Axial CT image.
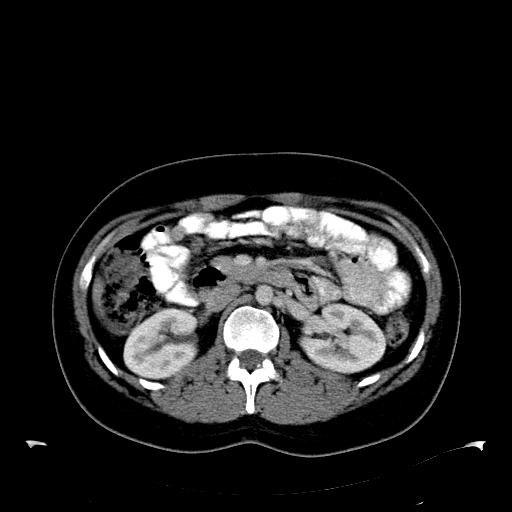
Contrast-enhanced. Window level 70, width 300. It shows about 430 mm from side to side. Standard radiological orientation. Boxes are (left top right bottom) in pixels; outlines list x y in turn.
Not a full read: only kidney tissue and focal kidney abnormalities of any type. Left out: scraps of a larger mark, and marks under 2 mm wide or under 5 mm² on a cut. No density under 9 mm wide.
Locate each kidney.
The right renal parenchyma is at (121 306 200 381). The left renal parenchyma is at (298 302 388 376); the slice crosses its interpolar region.
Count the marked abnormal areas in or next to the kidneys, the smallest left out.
None.
No lesion is recorded in either kidney on this cut.